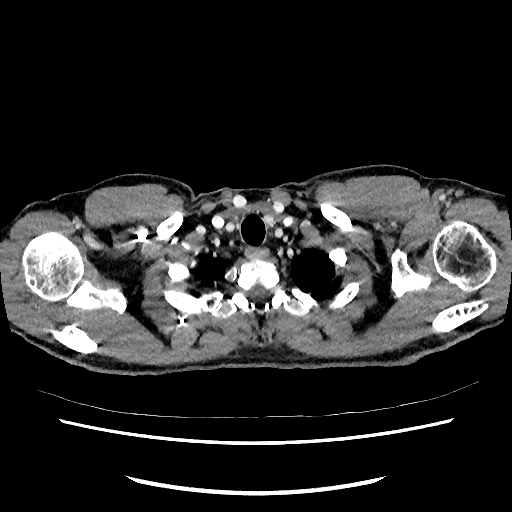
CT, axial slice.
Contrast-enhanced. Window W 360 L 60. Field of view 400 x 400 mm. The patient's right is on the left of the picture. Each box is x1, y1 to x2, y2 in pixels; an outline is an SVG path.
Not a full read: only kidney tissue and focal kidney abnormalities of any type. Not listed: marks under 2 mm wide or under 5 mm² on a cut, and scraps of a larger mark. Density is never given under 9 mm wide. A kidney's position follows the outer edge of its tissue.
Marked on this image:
This slice is about 28 cm above the level of the kidneys and shows no kidney.